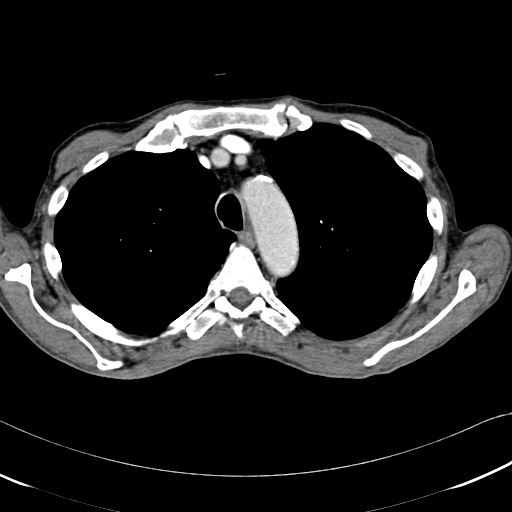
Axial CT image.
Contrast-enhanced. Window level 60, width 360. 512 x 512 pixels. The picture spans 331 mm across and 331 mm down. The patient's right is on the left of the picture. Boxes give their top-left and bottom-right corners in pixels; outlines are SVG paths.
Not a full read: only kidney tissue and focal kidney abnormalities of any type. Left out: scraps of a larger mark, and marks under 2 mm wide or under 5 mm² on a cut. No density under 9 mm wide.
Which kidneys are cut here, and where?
This slice is about 18 cm above the level of the kidneys and shows no kidney.
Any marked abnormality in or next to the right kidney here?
No.
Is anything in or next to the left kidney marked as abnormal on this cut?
No.